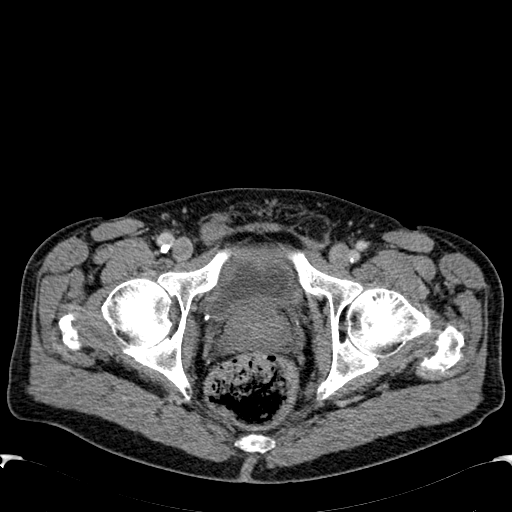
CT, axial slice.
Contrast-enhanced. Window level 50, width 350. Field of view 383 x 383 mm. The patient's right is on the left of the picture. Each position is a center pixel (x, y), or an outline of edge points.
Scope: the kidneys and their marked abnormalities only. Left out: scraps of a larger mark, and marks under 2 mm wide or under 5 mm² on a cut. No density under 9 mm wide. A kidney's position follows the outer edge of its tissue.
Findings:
This slice is about 18 cm below the level of the kidneys and shows no kidney.